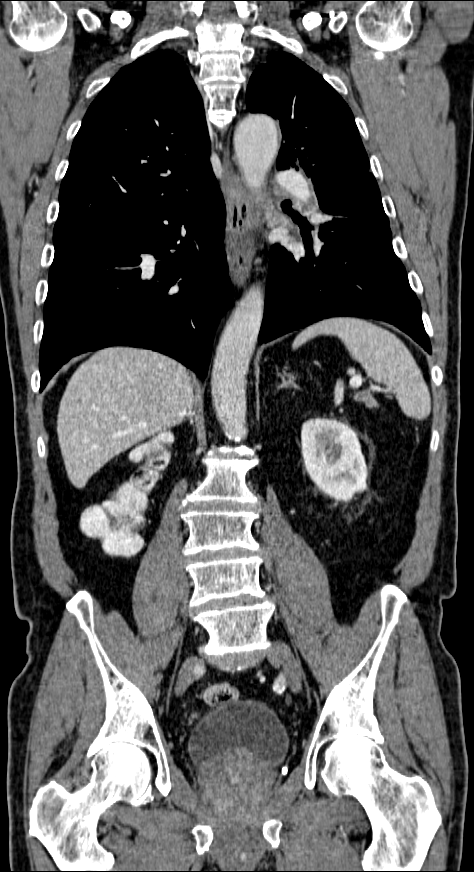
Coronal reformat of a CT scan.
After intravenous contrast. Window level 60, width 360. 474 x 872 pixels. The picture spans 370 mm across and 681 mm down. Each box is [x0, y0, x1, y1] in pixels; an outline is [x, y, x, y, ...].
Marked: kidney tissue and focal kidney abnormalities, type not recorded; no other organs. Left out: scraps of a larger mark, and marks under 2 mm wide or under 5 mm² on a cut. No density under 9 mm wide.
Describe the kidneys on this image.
No right kidney on this image. Left kidney tissue: [300, 417, 369, 503].
No focal abnormality is marked in the left kidney on this image.